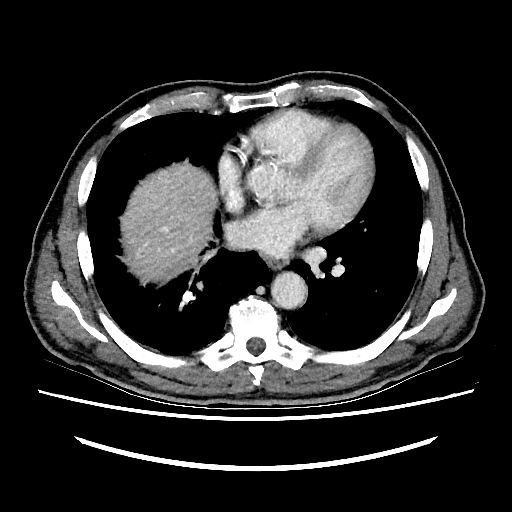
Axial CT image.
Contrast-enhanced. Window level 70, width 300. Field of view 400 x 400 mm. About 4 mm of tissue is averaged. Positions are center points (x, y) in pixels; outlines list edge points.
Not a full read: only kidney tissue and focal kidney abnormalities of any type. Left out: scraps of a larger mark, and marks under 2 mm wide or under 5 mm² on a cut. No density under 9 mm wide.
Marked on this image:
No kidney is on this slice, which lies about 9 cm above the level of the kidneys.